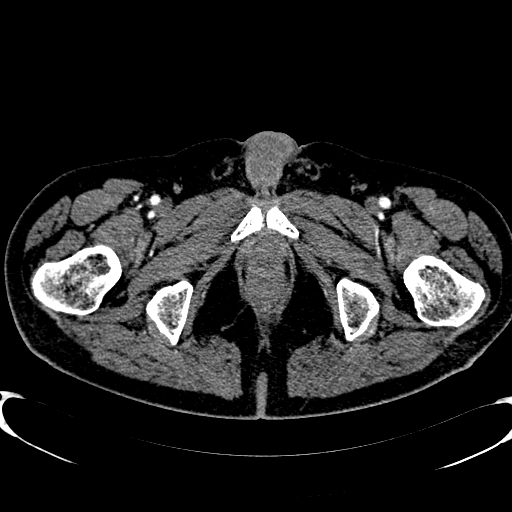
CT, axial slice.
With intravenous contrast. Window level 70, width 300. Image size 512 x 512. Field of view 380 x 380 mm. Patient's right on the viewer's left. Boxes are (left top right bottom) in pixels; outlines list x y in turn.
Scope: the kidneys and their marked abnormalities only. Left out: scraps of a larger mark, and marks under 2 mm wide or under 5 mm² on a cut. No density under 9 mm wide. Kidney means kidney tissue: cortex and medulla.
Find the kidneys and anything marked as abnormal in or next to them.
The slice lies below the level of the kidneys, by about 23 cm; no kidney tissue is cut.